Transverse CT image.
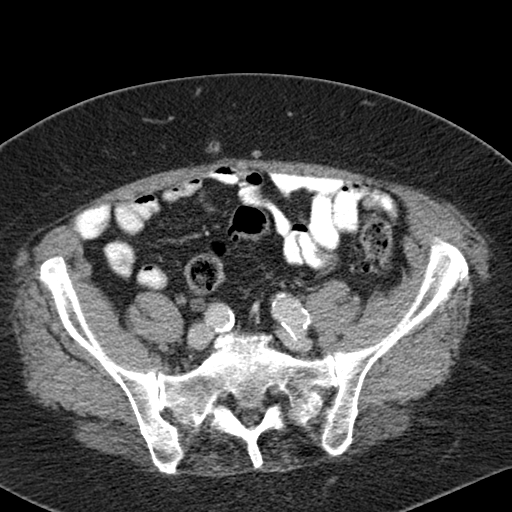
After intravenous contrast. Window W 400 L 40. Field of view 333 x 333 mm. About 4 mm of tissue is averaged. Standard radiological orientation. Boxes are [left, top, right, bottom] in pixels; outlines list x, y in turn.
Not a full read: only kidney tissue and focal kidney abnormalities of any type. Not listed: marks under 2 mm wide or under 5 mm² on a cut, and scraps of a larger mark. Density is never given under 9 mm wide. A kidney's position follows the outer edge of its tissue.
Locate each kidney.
This slice is about 7 cm below the level of the kidneys and shows no kidney.
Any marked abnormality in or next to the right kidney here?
No.
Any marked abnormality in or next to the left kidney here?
No.